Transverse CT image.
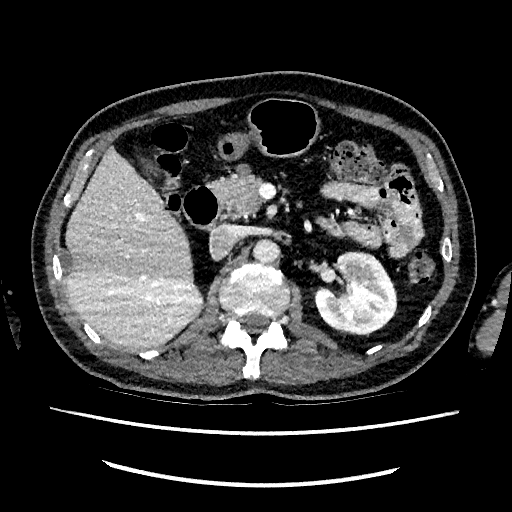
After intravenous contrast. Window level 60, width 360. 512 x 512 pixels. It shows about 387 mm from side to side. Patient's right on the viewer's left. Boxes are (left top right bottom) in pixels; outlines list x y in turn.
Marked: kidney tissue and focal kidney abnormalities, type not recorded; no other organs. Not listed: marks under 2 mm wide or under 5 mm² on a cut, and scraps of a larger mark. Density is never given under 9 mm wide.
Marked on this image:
There is no right kidney. Left kidney tissue: (313 251 398 336); the slice crosses its interpolar region.
No focal abnormality is marked in the left kidney on this image.